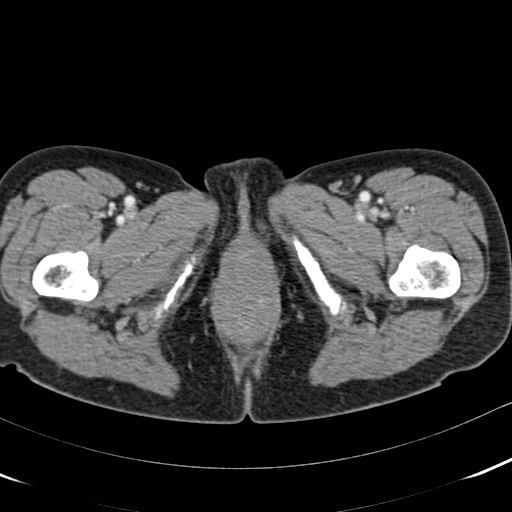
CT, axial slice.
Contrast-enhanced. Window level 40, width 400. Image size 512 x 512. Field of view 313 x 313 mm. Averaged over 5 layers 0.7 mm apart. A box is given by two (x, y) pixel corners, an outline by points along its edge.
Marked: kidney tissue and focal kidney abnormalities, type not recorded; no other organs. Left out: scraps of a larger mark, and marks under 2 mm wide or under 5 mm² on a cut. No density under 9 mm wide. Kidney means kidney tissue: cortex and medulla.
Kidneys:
The slice lies below the level of the kidneys, by roughly 23 cm; no kidney tissue is cut.